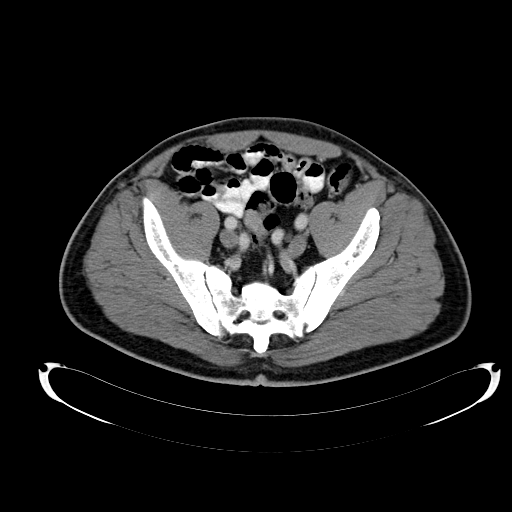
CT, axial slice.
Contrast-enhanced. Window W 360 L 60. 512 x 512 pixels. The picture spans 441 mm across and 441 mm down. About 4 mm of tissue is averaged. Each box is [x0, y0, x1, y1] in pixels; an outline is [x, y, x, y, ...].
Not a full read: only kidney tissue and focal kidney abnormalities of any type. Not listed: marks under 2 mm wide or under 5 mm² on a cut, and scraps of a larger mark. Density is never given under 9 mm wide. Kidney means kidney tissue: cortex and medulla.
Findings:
No kidney is on this slice, which lies roughly 10 cm below the level of the kidneys.